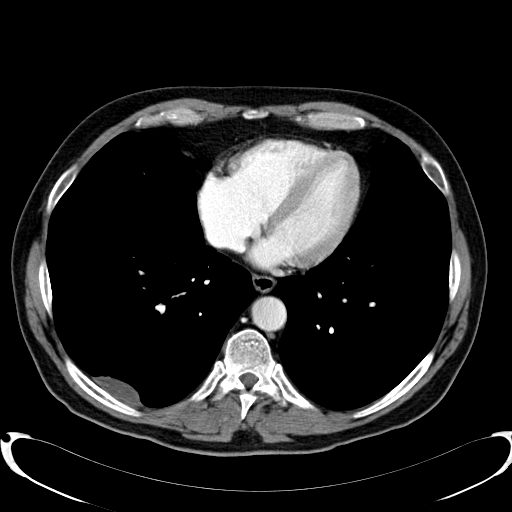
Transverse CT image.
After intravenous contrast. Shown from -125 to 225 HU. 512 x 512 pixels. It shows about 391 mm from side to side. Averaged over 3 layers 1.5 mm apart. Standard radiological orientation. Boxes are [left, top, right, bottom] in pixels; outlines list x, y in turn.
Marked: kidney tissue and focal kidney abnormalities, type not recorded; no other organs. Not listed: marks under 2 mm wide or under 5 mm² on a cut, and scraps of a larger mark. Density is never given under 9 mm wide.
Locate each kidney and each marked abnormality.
The slice lies above the level of the kidney, by roughly 11 cm; no kidney tissue is cut.